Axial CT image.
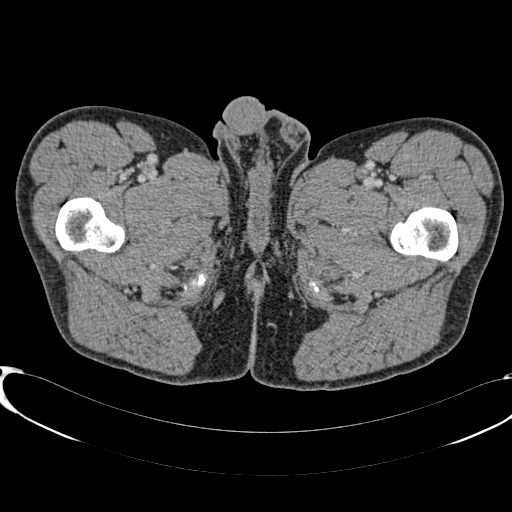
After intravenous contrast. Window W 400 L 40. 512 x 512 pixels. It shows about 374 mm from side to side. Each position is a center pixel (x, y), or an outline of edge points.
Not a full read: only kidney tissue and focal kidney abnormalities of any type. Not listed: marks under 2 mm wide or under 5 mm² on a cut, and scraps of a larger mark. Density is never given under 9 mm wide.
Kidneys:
This slice is about 26 cm below the level of the kidneys and shows no kidney.